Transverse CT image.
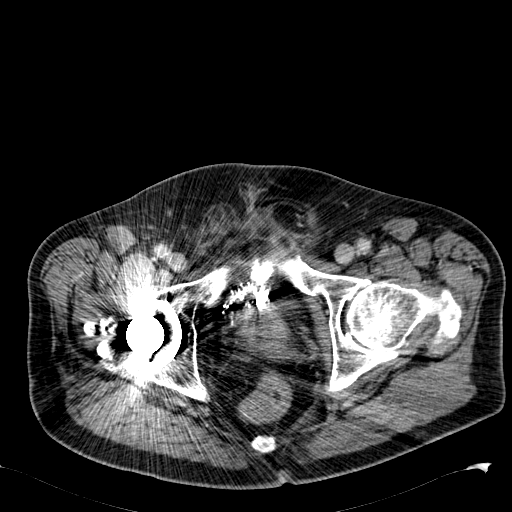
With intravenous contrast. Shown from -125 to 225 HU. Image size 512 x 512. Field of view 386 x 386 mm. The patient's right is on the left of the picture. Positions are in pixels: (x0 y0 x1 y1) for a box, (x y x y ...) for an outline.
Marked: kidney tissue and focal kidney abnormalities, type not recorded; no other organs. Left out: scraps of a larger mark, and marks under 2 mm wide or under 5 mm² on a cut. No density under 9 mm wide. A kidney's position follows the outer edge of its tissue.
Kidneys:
This slice is about 15 cm below the level of the kidney and shows no kidney.